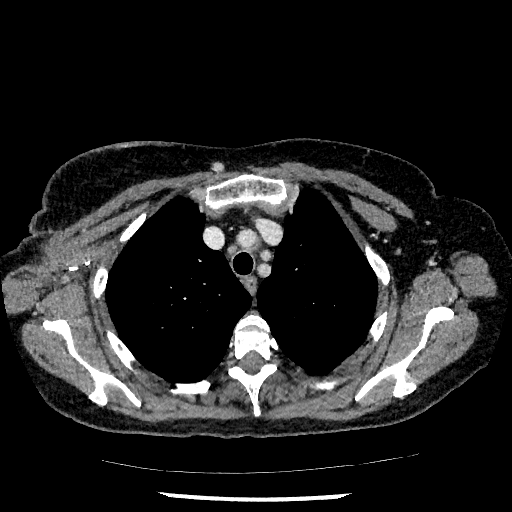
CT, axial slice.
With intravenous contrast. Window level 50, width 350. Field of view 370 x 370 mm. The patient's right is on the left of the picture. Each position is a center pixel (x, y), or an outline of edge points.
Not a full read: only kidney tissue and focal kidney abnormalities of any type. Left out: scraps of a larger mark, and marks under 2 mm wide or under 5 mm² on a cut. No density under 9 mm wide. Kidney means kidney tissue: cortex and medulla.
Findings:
No kidney is on this slice, which lies roughly 23 cm above the level of the kidneys.